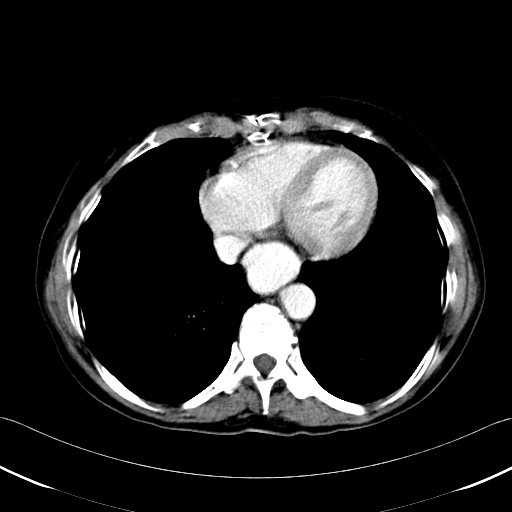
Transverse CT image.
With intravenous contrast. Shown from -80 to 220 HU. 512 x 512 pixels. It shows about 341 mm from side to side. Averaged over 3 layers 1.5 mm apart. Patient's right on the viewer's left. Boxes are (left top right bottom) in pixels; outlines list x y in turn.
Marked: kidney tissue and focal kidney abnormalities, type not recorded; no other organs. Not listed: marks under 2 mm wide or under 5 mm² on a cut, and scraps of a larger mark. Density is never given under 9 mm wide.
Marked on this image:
This slice is roughly 5 cm above the level of the kidneys and shows no kidney.